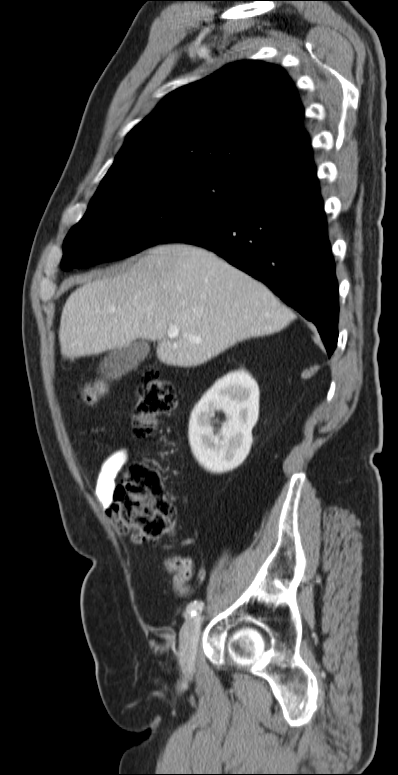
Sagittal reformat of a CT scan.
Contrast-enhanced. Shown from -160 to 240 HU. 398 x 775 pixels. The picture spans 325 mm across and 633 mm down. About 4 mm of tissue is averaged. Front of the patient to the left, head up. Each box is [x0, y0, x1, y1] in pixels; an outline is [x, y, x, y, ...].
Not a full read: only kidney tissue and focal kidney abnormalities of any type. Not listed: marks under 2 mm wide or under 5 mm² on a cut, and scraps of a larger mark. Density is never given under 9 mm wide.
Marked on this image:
Right kidney [187, 369, 261, 475].
Focal lesion of the right kidney, 11 x 6 mm, at [212, 427, 224, 441].